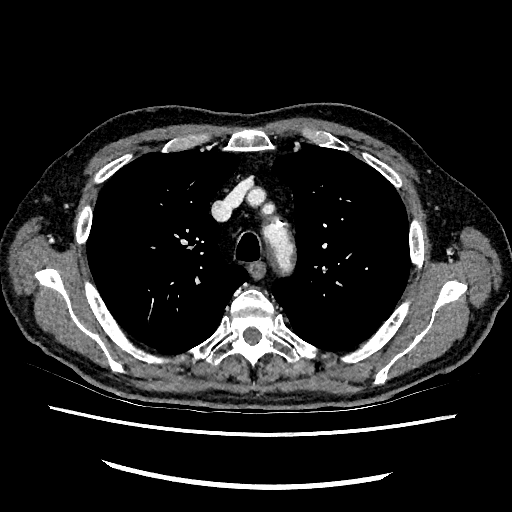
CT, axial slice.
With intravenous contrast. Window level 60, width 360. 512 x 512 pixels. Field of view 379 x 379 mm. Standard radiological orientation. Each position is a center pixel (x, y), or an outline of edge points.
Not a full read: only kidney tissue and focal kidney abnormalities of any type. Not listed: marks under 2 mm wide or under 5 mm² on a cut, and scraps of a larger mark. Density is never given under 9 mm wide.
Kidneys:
No kidney is on this slice, which lies about 21 cm above the level of the kidneys.